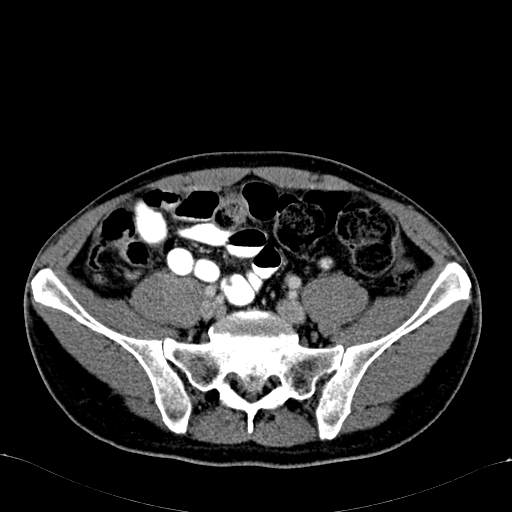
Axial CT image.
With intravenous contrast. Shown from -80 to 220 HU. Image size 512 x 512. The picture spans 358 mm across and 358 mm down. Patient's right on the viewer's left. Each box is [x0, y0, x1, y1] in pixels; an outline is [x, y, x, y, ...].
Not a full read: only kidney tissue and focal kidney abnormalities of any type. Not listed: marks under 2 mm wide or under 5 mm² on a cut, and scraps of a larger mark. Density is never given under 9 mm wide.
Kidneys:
No kidney is on this slice, which lies roughly 6 cm below the level of the kidney.